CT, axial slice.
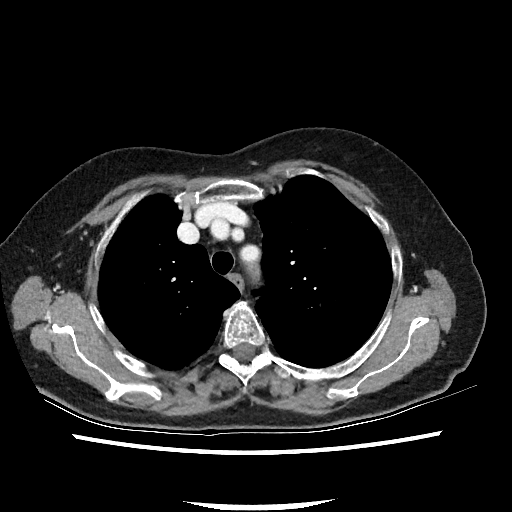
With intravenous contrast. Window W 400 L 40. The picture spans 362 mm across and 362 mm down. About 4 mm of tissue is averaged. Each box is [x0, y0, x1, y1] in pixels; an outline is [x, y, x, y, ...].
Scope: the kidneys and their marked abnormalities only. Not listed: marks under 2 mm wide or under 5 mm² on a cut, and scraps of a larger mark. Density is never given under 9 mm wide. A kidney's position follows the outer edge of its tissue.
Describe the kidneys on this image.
The slice lies above the level of the kidneys, by roughly 21 cm; no kidney tissue is cut.